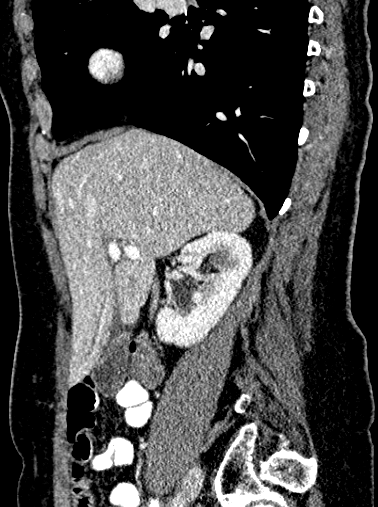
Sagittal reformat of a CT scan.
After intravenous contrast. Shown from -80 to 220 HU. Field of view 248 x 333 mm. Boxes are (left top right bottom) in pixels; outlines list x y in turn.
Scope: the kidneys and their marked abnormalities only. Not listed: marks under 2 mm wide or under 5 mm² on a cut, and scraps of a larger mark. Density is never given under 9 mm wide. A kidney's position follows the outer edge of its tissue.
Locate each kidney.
The right renal parenchyma is at (155 229 255 349).
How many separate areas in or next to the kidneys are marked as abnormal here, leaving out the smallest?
None.
The right kidney shows no marked lesion here.